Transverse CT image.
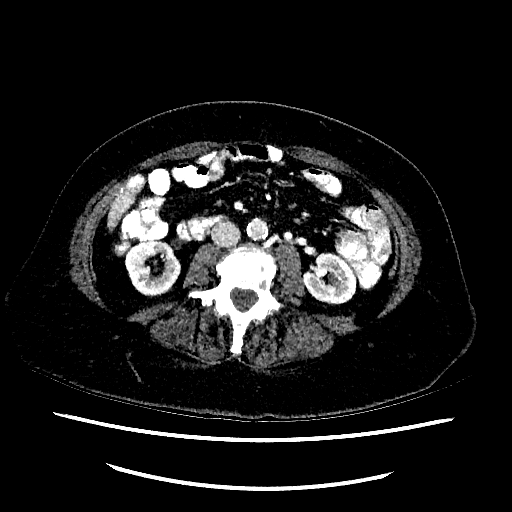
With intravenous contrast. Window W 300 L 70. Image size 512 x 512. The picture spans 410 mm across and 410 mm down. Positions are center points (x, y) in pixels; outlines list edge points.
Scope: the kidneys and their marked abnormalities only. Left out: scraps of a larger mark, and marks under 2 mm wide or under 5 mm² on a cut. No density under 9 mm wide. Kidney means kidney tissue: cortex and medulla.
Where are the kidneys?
Right kidney tissue: outline (144, 241) (162, 241) (162, 243) (167, 244) (172, 250) (180, 266) (180, 273) (178, 278) (171, 288) (168, 291) (154, 296) (138, 291) (134, 286) (132, 280) (128, 276) (127, 267) (125, 266) (125, 260) (128, 252) (133, 247). Left kidney tissue: outline (323, 254) (332, 254) (339, 257) (350, 269) (356, 280) (354, 294) (349, 300) (343, 303) (332, 304) (317, 299) (311, 294) (304, 283) (305, 272) (310, 271) (324, 280) (329, 285) (334, 283) (334, 274) (326, 267) (320, 266) (317, 263) (317, 257), cut through its lower third.
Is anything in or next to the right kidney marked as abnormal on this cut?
None to list on this cut.
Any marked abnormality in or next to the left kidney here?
No. No abnormality is recorded in the left kidney on this cut.